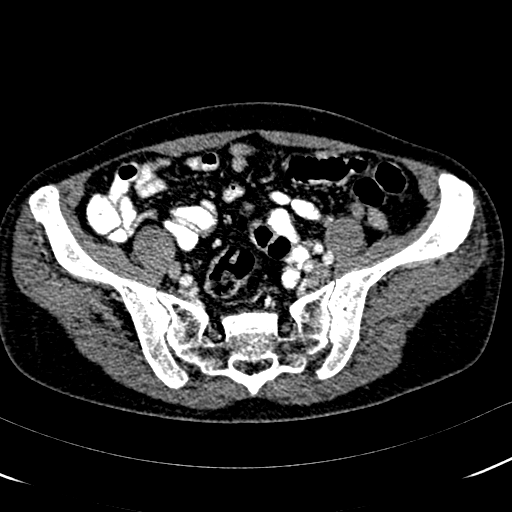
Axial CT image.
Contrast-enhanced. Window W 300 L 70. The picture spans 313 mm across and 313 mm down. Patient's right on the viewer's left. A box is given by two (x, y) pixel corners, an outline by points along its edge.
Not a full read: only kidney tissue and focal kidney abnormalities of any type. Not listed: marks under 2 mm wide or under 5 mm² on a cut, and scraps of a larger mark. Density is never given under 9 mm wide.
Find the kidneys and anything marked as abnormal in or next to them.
This slice is roughly 9 cm below the level of the kidneys and shows no kidney.